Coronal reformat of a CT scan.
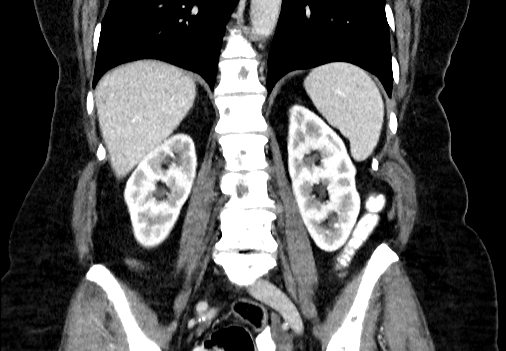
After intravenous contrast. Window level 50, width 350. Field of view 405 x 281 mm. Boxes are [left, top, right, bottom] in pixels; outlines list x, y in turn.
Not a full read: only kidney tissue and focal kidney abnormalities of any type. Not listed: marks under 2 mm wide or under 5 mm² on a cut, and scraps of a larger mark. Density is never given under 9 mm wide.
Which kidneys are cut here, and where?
Right kidney [122, 132, 198, 249]. Left kidney tissue: [286, 103, 362, 254].
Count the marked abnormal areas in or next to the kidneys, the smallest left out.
None to list on this cut.
No focal abnormality is marked in the left kidney on this image.